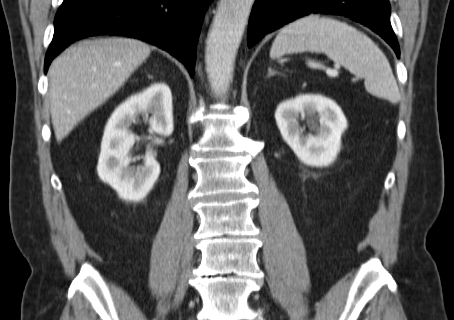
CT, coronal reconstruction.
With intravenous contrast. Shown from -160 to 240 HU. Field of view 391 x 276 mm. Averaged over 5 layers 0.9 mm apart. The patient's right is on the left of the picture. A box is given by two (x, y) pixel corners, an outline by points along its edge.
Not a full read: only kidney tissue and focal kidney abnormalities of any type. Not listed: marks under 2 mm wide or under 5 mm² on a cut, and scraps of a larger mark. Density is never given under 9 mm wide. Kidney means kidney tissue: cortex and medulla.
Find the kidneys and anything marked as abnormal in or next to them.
The right renal parenchyma is at (95, 81)-(175, 204). Left kidney tissue: (274, 91)-(349, 169).
No focal abnormality is marked in either kidney on this image.